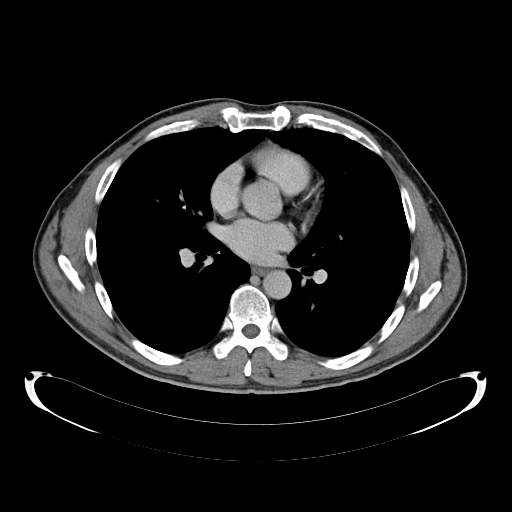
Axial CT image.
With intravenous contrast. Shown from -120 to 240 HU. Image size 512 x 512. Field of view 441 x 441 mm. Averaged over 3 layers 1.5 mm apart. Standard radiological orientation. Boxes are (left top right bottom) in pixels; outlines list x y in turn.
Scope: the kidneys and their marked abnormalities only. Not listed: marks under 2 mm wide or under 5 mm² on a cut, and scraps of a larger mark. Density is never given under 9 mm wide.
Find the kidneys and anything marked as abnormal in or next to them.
The slice lies above the level of the kidneys, by about 14 cm; no kidney tissue is cut.